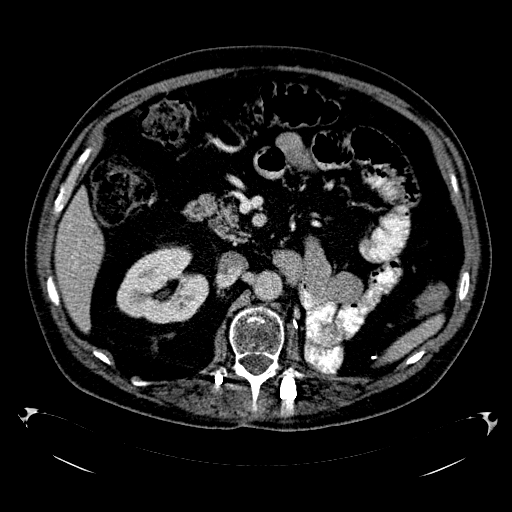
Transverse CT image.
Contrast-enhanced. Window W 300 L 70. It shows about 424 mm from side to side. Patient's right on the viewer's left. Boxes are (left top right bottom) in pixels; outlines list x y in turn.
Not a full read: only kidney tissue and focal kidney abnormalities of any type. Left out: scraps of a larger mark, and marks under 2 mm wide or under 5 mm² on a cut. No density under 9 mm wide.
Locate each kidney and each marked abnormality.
Right kidney tissue: outline (162 249 185 250 190 254 190 261 182 271 181 276 170 279 160 289 156 290 152 294 152 297 157 302 172 302 177 295 177 291 181 283 191 276 204 277 209 286 209 292 203 304 199 307 196 312 186 320 169 323 150 323 149 321 140 317 131 316 131 314 125 313 122 308 120 310 117 303 117 296 127 274 136 263 148 255 158 252). There is no left kidney.
No focal abnormality is marked in the right kidney on this image.